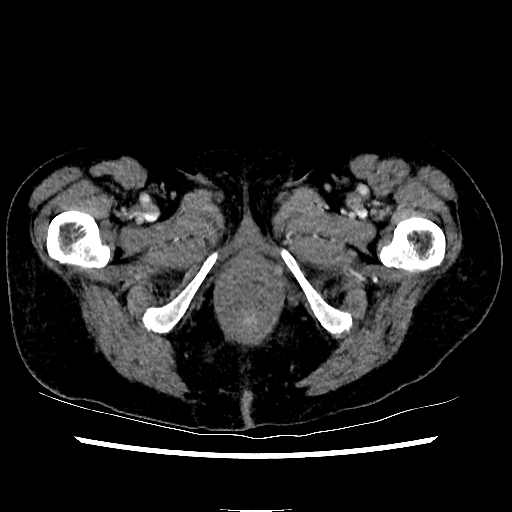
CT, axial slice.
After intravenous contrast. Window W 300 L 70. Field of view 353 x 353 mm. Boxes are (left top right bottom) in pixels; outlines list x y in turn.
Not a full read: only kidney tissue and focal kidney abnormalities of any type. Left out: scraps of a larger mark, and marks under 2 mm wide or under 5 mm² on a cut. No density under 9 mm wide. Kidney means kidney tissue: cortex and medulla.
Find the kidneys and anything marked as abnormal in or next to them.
The slice lies below the level of the kidneys, by roughly 20 cm; no kidney tissue is cut.